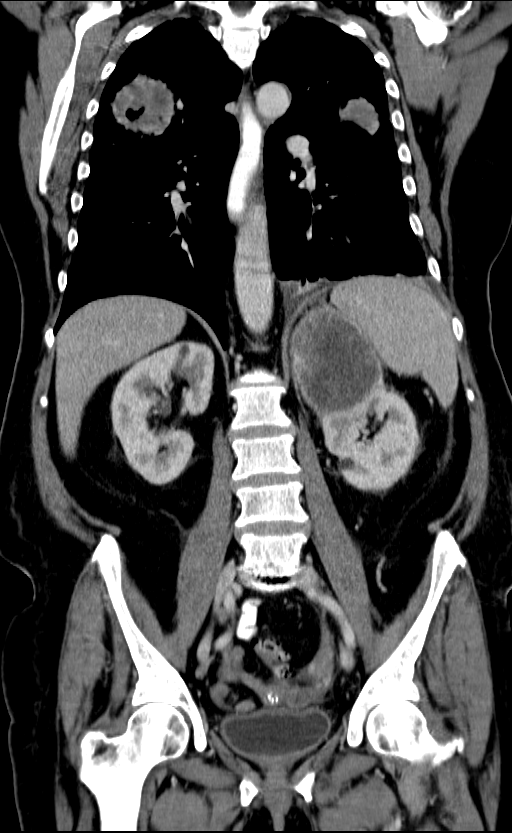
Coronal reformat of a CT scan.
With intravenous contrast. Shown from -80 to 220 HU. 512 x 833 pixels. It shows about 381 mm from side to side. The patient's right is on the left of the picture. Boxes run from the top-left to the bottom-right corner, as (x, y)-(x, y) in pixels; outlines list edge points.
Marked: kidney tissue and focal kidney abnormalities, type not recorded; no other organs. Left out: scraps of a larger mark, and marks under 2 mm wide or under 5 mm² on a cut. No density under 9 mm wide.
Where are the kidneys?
Right kidney tissue: (110, 339)-(216, 488). Left kidney tissue: outline (372, 390) (384, 390) (391, 393) (395, 393) (402, 397) (409, 405) (414, 414) (418, 432) (418, 446) (415, 459) (410, 469) (392, 487) (385, 491) (362, 491) (349, 484) (344, 479) (342, 470) (350, 469) (354, 464) (354, 462) (350, 458) (340, 460) (329, 451) (325, 443) (325, 436) (322, 429) (322, 418) (324, 416) (347, 410) (366, 398).
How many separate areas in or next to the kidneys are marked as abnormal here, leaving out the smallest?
Three.
10 x 8 mm focal lesion of the right kidney, upper pole, at (178, 344)-(192, 356).
Mass next to the left kidney, 82 x 61 mm, outline (321, 304) (331, 304) (338, 310) (344, 312) (357, 324) (367, 339) (378, 360) (378, 374) (370, 395) (347, 411) (340, 413) (321, 414) (314, 408) (303, 393) (295, 365) (293, 339) (297, 326) (310, 309); more likely arising from the adrenal gland than from the kidney; attenuation near 30 HU, darker than the nearby kidney tissue (about 100 HU).
The left kidney has a focal lesion of 13 x 9 mm, medial part, at (336, 457)-(355, 471); attenuation near 5 HU, close to water in density.